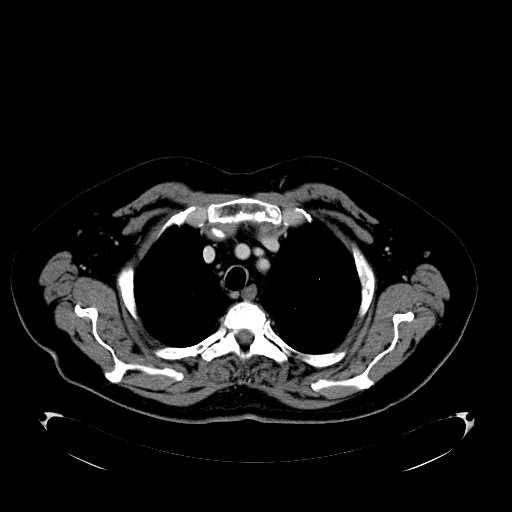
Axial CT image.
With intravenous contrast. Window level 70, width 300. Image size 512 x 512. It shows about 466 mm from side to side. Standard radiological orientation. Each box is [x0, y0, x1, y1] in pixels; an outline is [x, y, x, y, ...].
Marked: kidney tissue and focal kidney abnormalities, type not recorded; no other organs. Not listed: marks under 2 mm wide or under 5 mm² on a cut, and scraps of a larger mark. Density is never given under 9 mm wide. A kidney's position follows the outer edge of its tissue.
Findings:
This slice is about 26 cm above the level of the kidneys and shows no kidney.